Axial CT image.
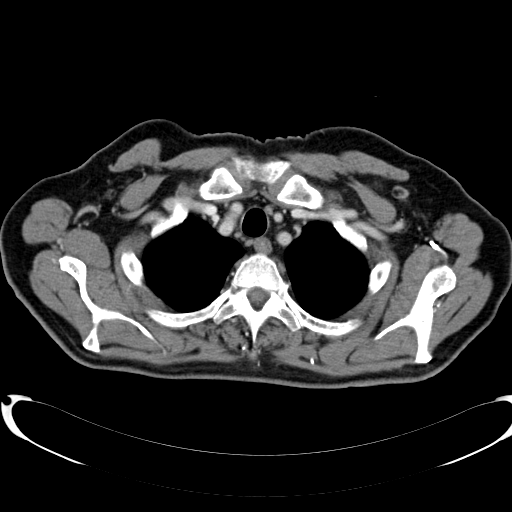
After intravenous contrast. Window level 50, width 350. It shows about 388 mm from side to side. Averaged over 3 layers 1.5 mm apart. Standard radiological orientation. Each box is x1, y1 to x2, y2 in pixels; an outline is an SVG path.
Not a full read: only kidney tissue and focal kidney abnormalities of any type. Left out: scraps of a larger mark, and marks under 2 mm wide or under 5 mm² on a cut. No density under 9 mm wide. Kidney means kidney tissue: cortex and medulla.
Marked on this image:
The slice lies above the level of the kidneys, by roughly 27 cm; no kidney tissue is cut.